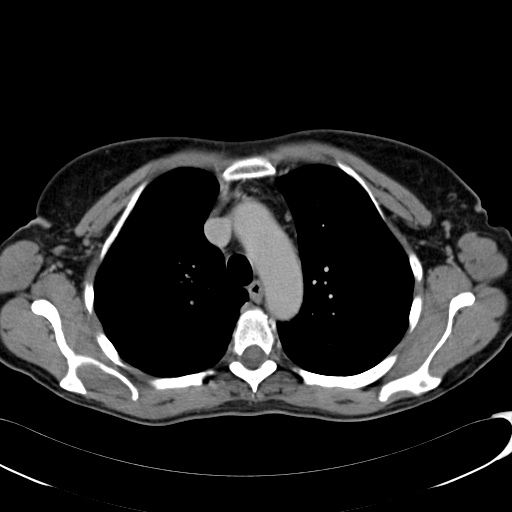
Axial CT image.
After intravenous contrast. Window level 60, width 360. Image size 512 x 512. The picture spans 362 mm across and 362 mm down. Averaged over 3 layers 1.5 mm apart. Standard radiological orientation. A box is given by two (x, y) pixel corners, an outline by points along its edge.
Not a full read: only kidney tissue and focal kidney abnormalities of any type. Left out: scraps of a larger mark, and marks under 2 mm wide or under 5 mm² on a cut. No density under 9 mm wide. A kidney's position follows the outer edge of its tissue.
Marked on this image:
No kidney is on this slice, which lies roughly 16 cm above the level of the kidneys.